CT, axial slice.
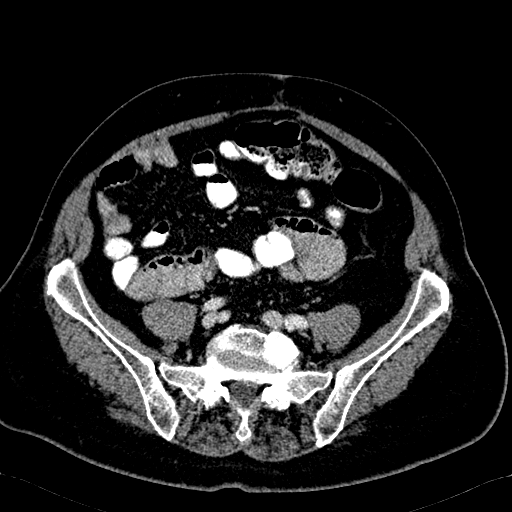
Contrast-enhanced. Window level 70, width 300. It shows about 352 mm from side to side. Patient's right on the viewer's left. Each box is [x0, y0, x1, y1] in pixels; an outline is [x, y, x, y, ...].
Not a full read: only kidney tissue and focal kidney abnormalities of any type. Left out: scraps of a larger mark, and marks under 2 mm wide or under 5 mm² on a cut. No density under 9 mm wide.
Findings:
No kidney is on this slice, which lies about 5 cm below the level of the kidney.